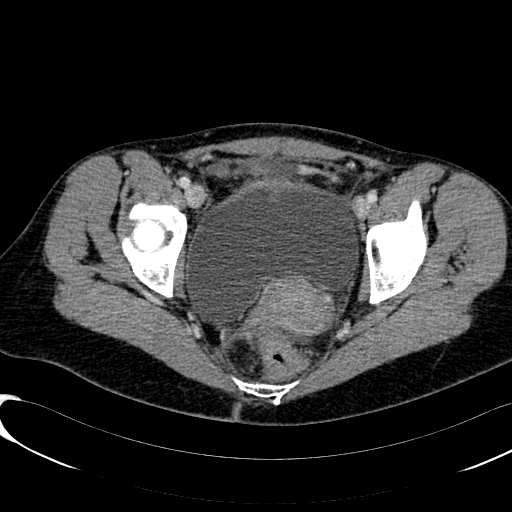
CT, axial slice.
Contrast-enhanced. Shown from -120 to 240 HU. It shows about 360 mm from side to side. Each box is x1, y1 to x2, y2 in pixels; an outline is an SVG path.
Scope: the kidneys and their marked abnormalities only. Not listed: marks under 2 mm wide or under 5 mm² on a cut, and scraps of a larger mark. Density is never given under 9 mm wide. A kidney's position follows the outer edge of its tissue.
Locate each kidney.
The slice lies below the level of the kidneys, by roughly 14 cm; no kidney tissue is cut.
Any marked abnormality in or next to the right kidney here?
No.
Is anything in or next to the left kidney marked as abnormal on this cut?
No.